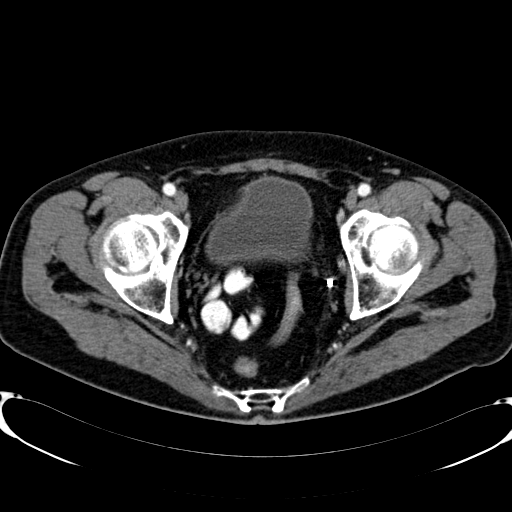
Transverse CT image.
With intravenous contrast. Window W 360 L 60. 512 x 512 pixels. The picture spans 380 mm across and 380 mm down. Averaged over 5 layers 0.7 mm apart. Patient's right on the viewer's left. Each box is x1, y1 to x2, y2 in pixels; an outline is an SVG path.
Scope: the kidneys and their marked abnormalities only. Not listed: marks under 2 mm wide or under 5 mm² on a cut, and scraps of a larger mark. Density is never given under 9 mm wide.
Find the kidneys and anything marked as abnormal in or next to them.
This slice is about 18 cm below the level of the kidneys and shows no kidney.